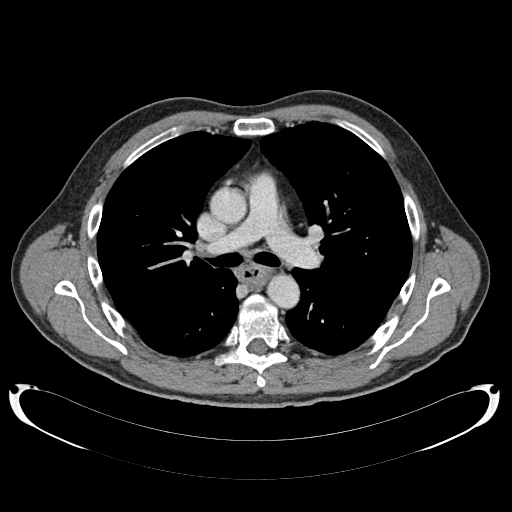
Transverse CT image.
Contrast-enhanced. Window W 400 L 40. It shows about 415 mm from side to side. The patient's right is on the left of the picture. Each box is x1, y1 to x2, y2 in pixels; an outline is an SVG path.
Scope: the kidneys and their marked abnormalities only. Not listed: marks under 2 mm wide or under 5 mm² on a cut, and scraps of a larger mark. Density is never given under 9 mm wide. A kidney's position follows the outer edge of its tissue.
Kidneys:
The slice lies above the level of the kidneys, by roughly 15 cm; no kidney tissue is cut.